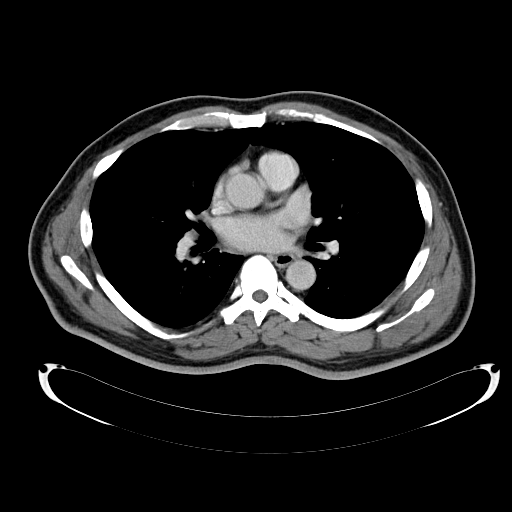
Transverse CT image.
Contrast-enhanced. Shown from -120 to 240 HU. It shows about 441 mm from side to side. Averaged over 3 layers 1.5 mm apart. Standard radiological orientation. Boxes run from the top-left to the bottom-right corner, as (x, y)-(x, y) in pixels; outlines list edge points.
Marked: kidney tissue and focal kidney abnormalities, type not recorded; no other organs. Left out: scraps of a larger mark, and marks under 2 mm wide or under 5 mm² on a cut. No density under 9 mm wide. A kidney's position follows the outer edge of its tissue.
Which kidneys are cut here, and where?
This slice is roughly 12 cm above the level of the kidneys and shows no kidney.
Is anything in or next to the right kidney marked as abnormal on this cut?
No.
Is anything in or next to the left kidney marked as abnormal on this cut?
No.